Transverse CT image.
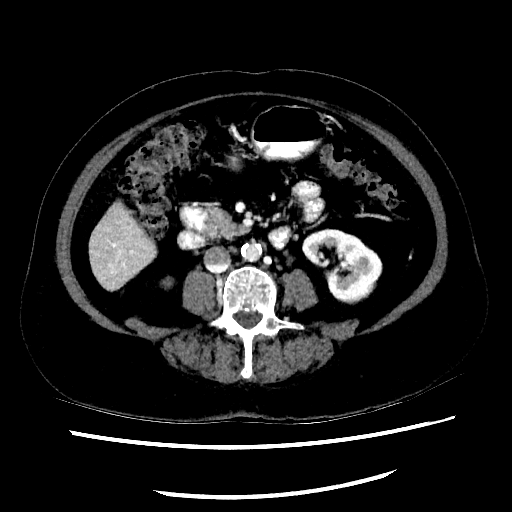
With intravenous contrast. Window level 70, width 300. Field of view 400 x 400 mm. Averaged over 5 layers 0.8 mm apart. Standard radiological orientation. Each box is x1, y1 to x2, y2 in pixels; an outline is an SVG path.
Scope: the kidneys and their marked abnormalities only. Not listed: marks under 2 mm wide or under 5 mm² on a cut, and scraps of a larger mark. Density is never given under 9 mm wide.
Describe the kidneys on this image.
Right kidney x1=164 y1=277 x2=173 y2=288. Left kidney tissue: outline M327 229L340 230L356 237L366 248L372 251L381 260V273H379L377 280L372 283V288L369 291V293L357 302L341 301L337 297H335L331 292L328 286V282L326 280L330 271L336 272L341 276L348 274V273L340 267V264L345 259L343 256L341 258L334 248L328 249L325 247L323 243L318 249V250L322 252L323 258L319 260L320 262L317 265L309 261L302 251L304 239L308 235L320 230Z.
No focal abnormality is marked in either kidney on this image.